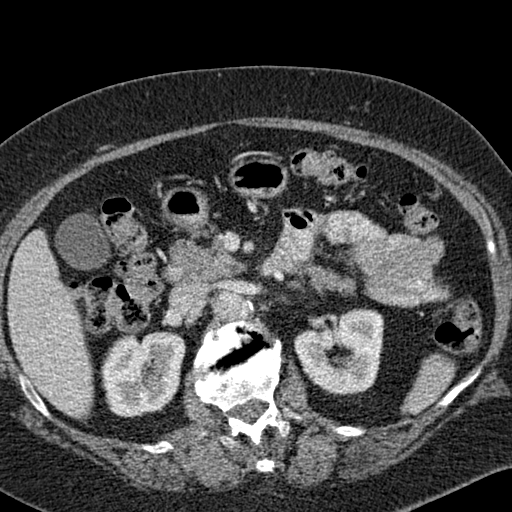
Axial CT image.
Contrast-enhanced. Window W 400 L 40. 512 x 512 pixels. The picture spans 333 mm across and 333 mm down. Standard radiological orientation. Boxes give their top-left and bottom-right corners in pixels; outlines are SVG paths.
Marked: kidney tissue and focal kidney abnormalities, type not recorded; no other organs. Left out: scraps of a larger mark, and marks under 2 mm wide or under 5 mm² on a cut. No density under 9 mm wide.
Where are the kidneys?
Right kidney tissue: outline M154 333H172L180 337L183 343L185 344V355L183 356V360L181 361L180 380L178 381L177 391L172 396L171 400L158 411L144 412L143 414L137 416H122L114 414L111 411L108 402L106 401V390L103 386V366L105 365L106 358L108 357L109 352L111 351L114 344L121 338L134 337L139 343H142L146 337Z, at the level of its upper pole. Left kidney tissue: outline M358 309L377 312L383 318V344L381 345L380 366L378 367L377 377L375 378V381L371 385V387H368L366 391L358 392L357 394H335L334 392L326 391L323 387L315 383L306 374V372L304 371L303 364L301 363L297 353L295 352V338L306 331H314L318 334L326 331H334L337 328L338 324L340 323V318L344 314L351 311H357Z.
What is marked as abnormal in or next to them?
No lesion is recorded in the right kidney on this cut.